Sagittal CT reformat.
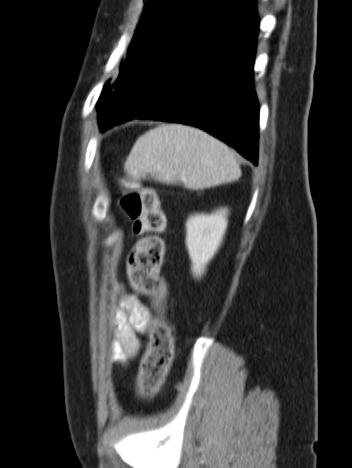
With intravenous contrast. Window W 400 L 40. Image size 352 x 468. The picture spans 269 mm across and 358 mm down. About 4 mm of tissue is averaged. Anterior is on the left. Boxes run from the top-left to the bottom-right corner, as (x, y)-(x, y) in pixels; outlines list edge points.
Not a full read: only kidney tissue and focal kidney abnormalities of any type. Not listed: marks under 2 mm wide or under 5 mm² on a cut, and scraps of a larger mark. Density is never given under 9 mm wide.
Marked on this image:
Left kidney tissue: outline (219, 210) (226, 210) (228, 212) (228, 226) (226, 229) (226, 233) (215, 256) (208, 264) (202, 276) (194, 276) (192, 271) (191, 259) (186, 244) (186, 222) (191, 216) (195, 214) (209, 214).
No focal abnormality is marked in the left kidney on this image.